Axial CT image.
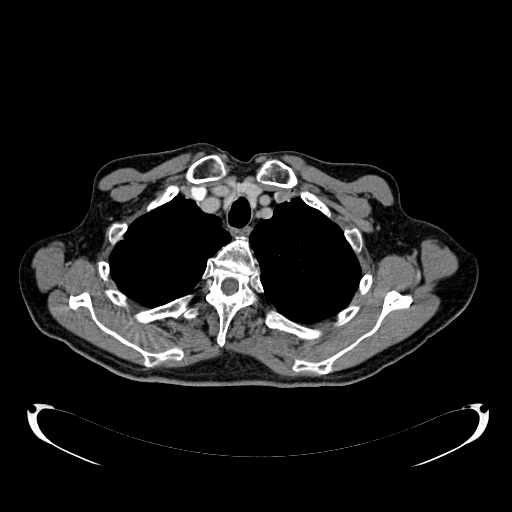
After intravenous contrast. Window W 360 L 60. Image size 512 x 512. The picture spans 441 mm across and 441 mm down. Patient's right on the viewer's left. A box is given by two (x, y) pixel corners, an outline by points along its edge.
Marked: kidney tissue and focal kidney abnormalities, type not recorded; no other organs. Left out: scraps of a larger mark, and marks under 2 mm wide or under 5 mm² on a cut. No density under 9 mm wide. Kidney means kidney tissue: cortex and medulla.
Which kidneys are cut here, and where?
The slice lies above the level of the kidneys, by roughly 23 cm; no kidney tissue is cut.
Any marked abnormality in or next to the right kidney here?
No.
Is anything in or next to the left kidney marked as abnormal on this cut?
No.